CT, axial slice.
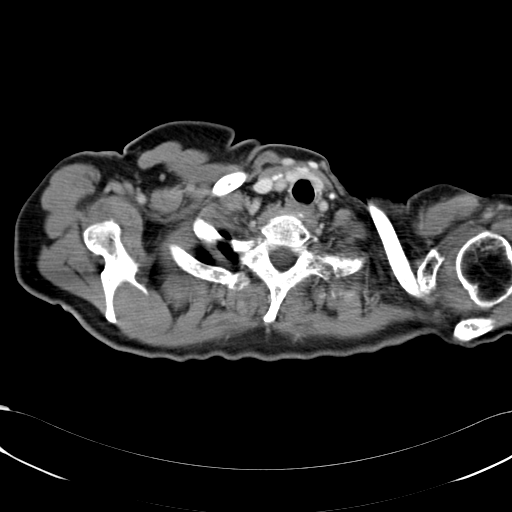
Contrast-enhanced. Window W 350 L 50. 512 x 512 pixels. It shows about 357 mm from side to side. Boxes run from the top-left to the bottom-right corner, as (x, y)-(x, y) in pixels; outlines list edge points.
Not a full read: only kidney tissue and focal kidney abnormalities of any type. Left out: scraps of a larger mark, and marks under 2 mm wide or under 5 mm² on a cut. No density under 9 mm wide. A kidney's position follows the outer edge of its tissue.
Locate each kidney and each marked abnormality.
The slice lies above the level of the kidneys, by about 27 cm; no kidney tissue is cut.